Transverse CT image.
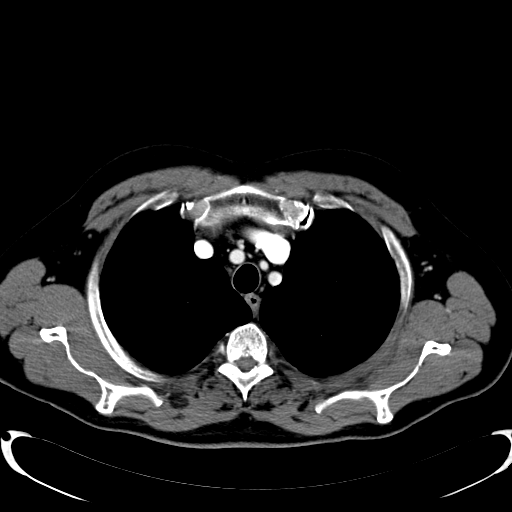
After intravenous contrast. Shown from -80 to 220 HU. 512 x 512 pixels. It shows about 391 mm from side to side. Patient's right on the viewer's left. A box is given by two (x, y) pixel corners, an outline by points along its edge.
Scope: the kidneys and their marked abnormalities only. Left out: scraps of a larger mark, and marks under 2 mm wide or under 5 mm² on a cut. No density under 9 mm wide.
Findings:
The slice lies above the level of the kidney, by about 27 cm; no kidney tissue is cut.